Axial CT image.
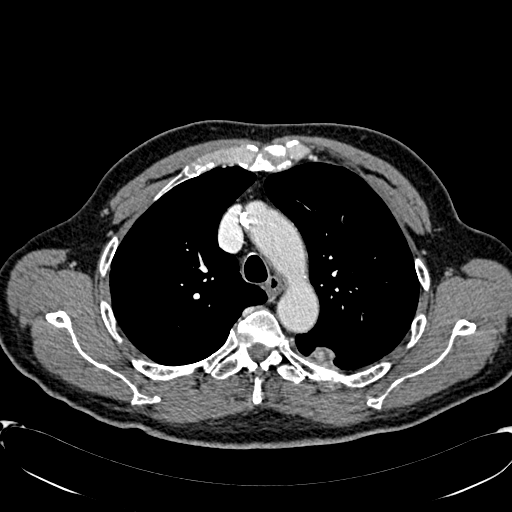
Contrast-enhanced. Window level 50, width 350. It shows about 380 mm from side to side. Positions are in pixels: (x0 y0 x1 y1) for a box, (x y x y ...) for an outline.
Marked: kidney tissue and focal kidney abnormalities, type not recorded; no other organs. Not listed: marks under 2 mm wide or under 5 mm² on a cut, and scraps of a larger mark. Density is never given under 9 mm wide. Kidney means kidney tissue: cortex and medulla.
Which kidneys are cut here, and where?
No kidney is on this slice, which lies roughly 19 cm above the level of the kidney.
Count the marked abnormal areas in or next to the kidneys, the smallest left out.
None.